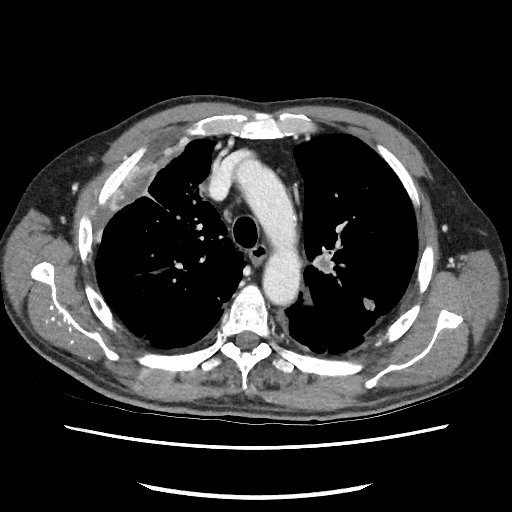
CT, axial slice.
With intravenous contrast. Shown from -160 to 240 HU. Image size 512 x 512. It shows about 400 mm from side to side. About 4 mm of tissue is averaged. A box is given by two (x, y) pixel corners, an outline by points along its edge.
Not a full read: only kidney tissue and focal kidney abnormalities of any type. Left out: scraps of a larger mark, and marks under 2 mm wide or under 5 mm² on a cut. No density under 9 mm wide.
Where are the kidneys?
The slice lies above the level of the kidneys, by roughly 17 cm; no kidney tissue is cut.
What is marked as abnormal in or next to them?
None.